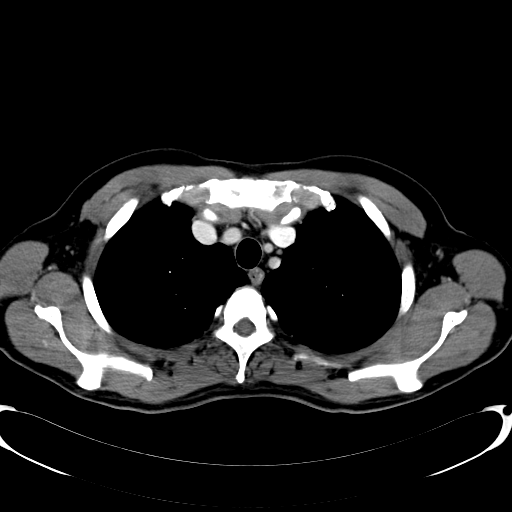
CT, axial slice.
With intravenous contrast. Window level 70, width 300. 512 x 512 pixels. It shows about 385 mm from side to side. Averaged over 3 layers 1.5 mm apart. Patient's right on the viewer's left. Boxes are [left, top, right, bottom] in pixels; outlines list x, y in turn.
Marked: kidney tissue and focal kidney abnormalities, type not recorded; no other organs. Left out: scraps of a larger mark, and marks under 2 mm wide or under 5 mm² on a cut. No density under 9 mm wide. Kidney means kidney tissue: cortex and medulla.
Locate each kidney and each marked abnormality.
This slice is roughly 27 cm above the level of the kidneys and shows no kidney.